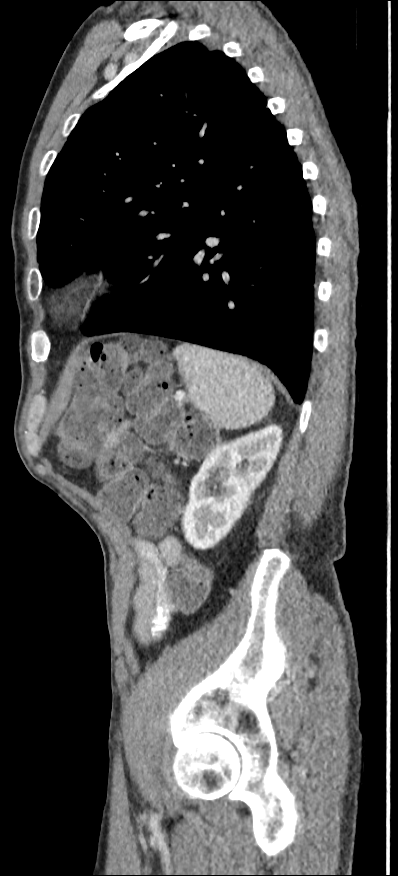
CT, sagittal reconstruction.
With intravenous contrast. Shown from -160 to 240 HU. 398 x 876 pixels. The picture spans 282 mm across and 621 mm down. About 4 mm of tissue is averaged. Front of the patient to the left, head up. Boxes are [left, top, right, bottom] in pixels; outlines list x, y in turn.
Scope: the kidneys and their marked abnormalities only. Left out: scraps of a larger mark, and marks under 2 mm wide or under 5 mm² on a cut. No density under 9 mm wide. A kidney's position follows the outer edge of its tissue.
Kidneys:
Left kidney tissue: outline [269, 425, 277, 425, 281, 428, 282, 445, 271, 468, 252, 495, 248, 507, 227, 536, 216, 546, 207, 549, 195, 548, 186, 539, 183, 529, 183, 514, 189, 501, 190, 485, 192, 479, 200, 471, 204, 459, 211, 455, 217, 448, 226, 443, 236, 440, 242, 436, 250, 434, 257, 430, 265, 428].
No lesion is recorded in the left kidney on this cut.